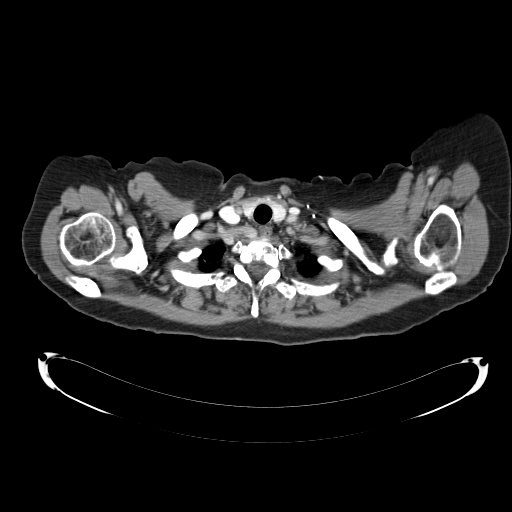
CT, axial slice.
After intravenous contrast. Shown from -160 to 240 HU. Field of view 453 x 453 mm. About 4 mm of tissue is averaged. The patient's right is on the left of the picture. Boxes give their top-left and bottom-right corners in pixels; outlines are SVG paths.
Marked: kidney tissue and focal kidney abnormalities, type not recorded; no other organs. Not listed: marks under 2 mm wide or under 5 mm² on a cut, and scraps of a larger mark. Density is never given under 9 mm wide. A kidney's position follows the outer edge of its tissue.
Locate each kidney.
This slice is roughly 26 cm above the level of the kidneys and shows no kidney.
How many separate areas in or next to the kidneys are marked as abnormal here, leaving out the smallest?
None.